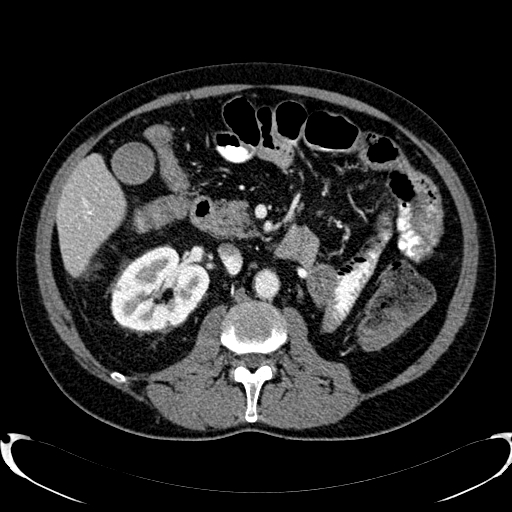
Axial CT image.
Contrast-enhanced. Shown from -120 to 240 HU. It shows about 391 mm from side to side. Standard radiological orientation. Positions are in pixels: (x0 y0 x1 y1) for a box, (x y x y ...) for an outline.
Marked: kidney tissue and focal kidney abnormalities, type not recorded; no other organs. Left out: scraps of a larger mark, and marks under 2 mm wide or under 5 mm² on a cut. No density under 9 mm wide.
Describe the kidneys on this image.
The right renal parenchyma is at (109 245 212 333), cut through its middle third. There is no left kidney.
The right kidney has a focal lesion of 5 x 5 mm, posterior part, at (165 320 174 329).